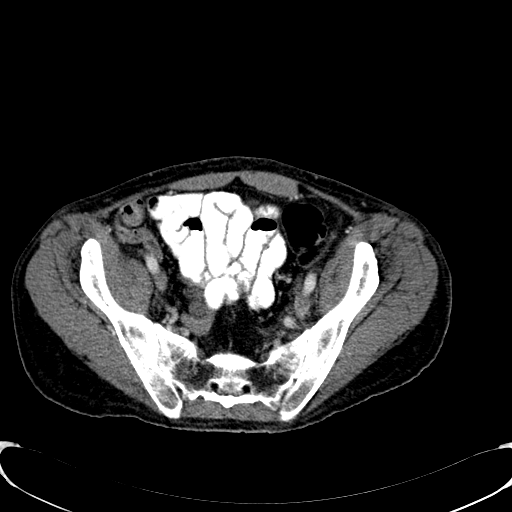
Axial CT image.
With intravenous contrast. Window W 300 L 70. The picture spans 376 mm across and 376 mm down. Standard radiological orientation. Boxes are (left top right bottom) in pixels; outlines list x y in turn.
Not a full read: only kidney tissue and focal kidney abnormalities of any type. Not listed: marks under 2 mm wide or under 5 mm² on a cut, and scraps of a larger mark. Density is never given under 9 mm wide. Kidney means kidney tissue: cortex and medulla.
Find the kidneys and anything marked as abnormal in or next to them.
This slice is roughly 10 cm below the level of the kidneys and shows no kidney.